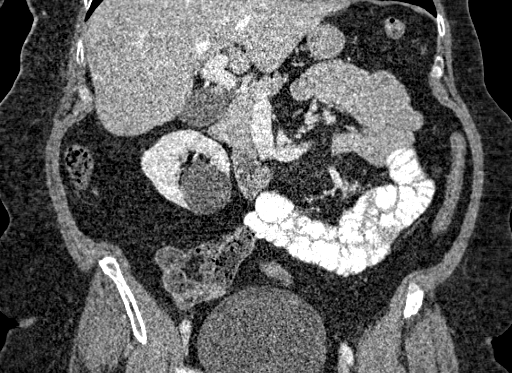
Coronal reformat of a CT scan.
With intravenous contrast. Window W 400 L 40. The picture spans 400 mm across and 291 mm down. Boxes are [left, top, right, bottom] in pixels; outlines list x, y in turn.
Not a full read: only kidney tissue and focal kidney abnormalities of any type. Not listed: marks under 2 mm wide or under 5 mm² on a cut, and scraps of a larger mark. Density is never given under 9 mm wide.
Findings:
Right kidney tissue: outline [183, 130, 199, 132, 216, 142, 228, 156, 231, 178, 230, 183, 221, 171, 209, 165, 210, 163, 203, 152, 197, 150, 189, 151, 185, 157, 179, 162, 178, 171, 178, 173, 180, 175, 183, 175, 181, 187, 187, 208, 176, 204, 162, 194, 145, 174, 142, 166, 142, 160, 145, 153, 156, 142, 175, 132]. The left kidney is not seen on this cut.
41 x 39 mm lesion of the right kidney, medial part, outline [195, 163, 208, 163, 215, 168, 221, 170, 227, 178, 231, 186, 231, 195, 221, 209, 211, 213, 198, 213, 187, 208, 183, 199, 181, 188, 182, 176, 184, 171]; average density 10 HU, darker than the nearby kidney tissue (about 150 HU).